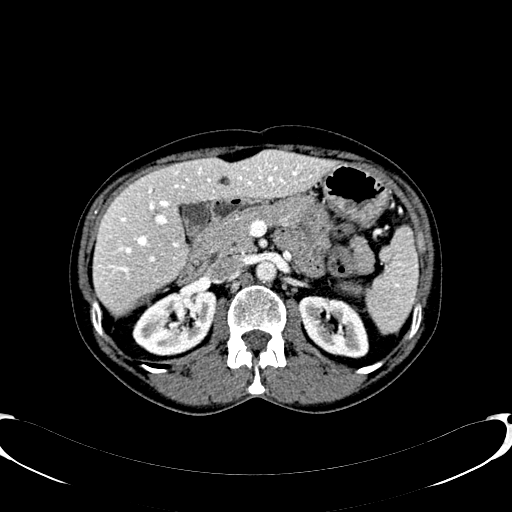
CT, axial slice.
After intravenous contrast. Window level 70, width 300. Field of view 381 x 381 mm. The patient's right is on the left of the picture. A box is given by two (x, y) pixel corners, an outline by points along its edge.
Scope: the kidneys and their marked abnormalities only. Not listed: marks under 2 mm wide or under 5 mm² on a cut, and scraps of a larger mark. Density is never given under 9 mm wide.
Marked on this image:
The right renal parenchyma is at (132, 291)-(218, 358), cut through its interpolar region. The left renal parenchyma is at (298, 295)-(370, 360).
No focal abnormality is marked in either kidney on this image.